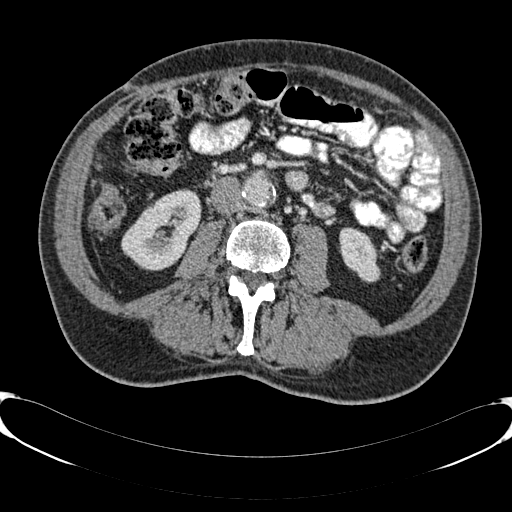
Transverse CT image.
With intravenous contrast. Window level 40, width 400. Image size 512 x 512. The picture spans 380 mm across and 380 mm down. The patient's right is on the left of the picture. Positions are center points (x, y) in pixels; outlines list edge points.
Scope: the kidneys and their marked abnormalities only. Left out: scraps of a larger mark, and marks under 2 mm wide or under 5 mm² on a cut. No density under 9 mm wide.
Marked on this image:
Right kidney tissue: outline (180, 190) (192, 191) (195, 193) (198, 199) (200, 199) (200, 225) (199, 223) (196, 230) (187, 237) (185, 252) (177, 261) (163, 269) (144, 269) (137, 265) (126, 255) (122, 247) (123, 237) (127, 231) (139, 221) (149, 202) (155, 202) (160, 200) (169, 193). Left kidney tissue: outline (344, 228) (355, 229) (359, 232) (365, 233) (363, 235) (370, 239) (374, 244) (377, 250) (376, 263) (380, 267) (380, 277) (378, 280) (366, 281) (346, 264) (343, 256) (341, 242) (341, 233) (344, 230), at the level of its lower pole.
No focal abnormality is marked in either kidney on this image.